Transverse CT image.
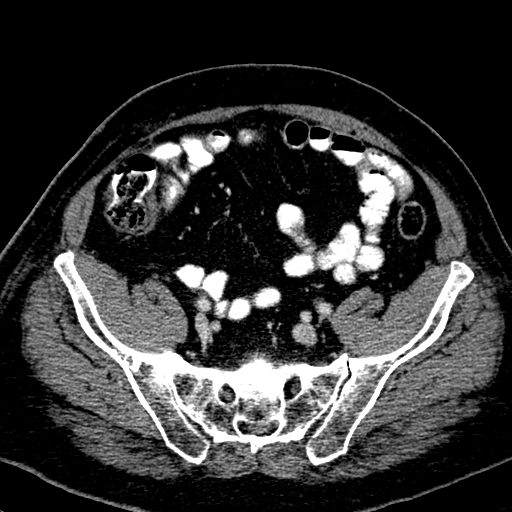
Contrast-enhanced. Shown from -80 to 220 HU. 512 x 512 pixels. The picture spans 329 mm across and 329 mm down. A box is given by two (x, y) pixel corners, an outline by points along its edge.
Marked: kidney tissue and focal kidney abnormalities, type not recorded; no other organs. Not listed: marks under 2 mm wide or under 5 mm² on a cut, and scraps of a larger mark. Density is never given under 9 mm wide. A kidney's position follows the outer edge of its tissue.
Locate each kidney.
The slice lies below the level of the kidneys, by about 8 cm; no kidney tissue is cut.
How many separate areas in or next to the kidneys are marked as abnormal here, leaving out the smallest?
None.